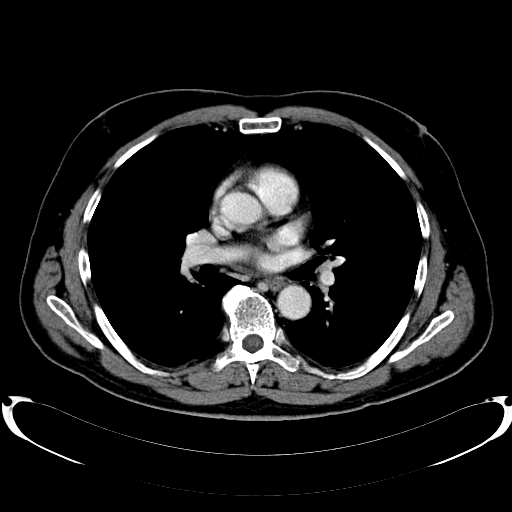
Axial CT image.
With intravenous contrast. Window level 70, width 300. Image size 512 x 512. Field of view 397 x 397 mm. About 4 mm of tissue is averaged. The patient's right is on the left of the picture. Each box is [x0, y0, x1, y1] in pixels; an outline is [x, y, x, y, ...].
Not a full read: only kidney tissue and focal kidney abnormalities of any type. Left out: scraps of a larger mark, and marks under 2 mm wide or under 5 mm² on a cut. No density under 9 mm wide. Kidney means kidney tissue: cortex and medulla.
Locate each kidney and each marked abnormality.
The slice lies above the level of the kidneys, by about 15 cm; no kidney tissue is cut.